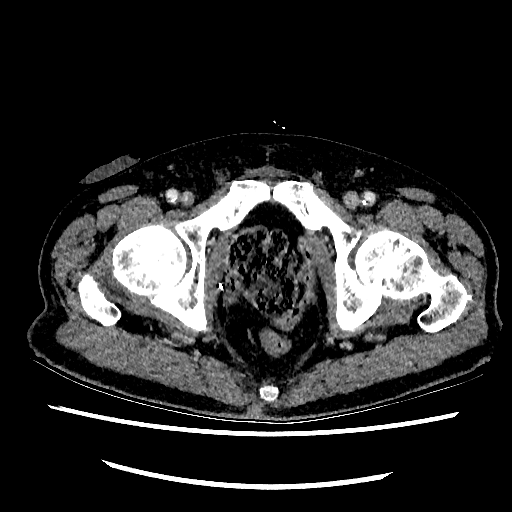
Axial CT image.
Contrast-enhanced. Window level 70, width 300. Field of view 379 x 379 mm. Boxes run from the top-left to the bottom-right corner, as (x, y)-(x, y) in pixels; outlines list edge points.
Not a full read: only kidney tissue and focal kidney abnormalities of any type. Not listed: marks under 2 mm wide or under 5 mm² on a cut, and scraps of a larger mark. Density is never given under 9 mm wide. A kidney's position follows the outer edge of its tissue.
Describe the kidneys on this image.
This slice is roughly 19 cm below the level of the kidneys and shows no kidney.